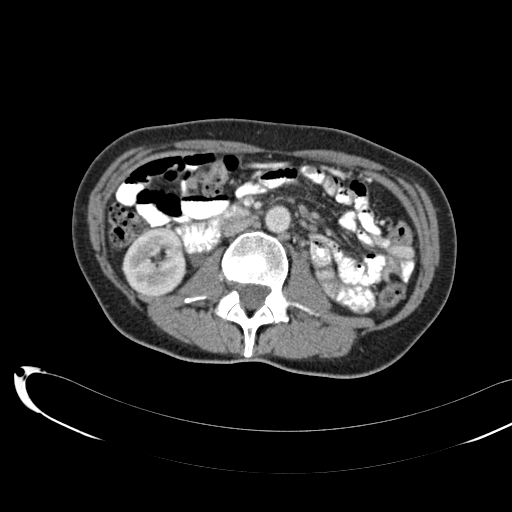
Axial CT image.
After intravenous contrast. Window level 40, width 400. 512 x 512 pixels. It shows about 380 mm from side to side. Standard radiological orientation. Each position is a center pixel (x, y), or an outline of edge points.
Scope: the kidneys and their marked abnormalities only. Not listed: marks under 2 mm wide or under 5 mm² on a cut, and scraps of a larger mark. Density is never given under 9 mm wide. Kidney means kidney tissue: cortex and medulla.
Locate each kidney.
Right kidney tissue: outline (155, 229) (168, 229) (179, 236) (181, 241) (182, 254) (185, 259) (185, 275) (183, 276) (181, 283) (174, 290) (168, 292) (167, 294) (155, 296) (154, 298) (146, 298) (139, 292) (133, 290) (128, 282) (127, 277) (124, 274) (123, 263) (125, 255) (127, 254) (129, 248) (132, 246) (132, 244) (135, 242) (137, 238) (150, 230). The left kidney is not seen on this cut.
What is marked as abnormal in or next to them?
No focal abnormality is marked in the right kidney on this image.